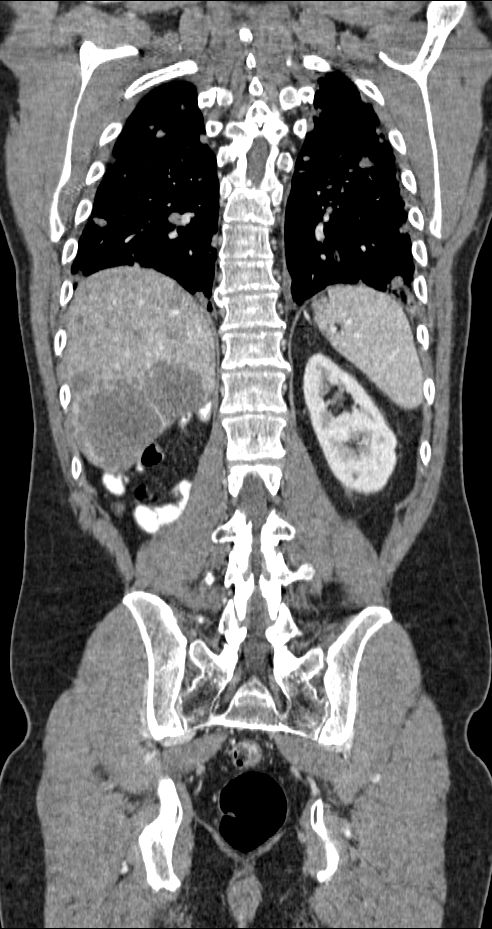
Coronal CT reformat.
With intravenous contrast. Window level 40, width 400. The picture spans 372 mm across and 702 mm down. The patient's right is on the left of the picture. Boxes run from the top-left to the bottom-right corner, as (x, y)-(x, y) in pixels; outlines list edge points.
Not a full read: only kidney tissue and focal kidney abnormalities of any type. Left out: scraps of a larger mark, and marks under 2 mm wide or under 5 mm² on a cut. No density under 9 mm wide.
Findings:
The right kidney is absent. The left renal parenchyma is at (302, 351)-(399, 496).
5 by 4 mm focal abnormality of the left kidney, lower pole, at (351, 472)-(358, 481).